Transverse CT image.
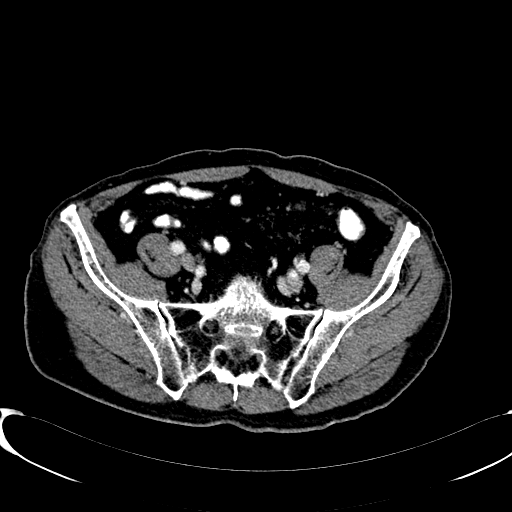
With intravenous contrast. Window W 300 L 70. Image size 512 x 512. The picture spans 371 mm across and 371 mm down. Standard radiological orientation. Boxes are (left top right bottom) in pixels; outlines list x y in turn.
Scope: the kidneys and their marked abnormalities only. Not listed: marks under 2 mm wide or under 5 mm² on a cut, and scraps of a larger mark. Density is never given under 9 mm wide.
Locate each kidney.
This slice is roughly 10 cm below the level of the kidneys and shows no kidney.
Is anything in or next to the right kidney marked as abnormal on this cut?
No.
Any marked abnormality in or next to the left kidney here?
No.